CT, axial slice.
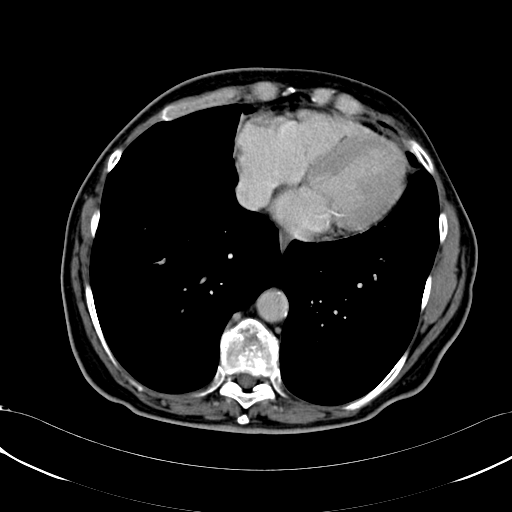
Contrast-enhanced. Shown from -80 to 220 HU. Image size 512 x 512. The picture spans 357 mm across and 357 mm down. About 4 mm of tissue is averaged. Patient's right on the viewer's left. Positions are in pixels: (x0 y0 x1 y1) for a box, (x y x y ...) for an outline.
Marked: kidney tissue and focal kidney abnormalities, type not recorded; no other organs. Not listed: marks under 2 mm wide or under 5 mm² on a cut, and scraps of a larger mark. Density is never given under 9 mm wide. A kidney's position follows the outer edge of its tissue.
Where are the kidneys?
No kidney is on this slice, which lies about 10 cm above the level of the kidneys.
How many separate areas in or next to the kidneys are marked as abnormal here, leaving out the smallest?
None.